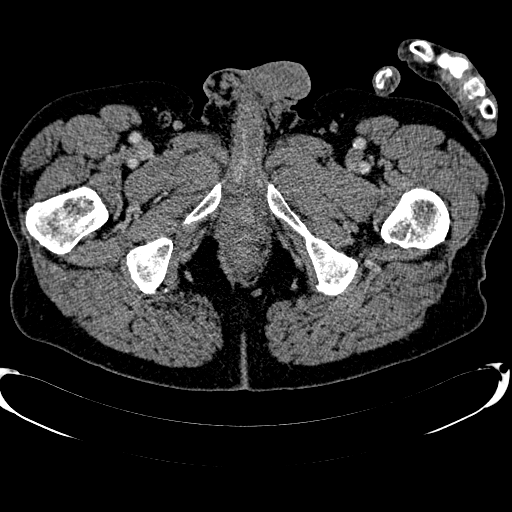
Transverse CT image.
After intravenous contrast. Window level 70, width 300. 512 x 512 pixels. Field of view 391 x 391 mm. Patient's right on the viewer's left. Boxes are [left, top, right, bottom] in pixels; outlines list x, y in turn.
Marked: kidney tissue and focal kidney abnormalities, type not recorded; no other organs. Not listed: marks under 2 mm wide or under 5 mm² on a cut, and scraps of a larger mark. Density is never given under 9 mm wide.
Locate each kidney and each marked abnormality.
This slice is about 22 cm below the level of the kidneys and shows no kidney.